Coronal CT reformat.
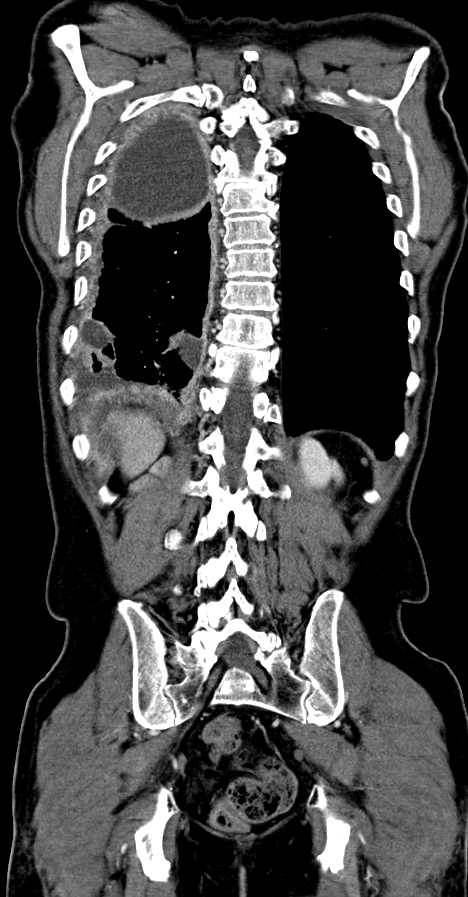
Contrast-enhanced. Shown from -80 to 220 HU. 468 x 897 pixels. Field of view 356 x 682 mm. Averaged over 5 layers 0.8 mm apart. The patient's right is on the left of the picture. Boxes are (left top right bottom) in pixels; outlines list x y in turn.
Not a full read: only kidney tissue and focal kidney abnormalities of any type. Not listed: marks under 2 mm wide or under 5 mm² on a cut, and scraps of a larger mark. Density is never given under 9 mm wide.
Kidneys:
The right kidney is not seen on this cut. Left kidney tissue: outline (305 437 311 437 317 440 325 449 328 455 336 460 343 472 343 480 340 485 332 481 325 491 320 489 314 489 308 486 301 472 299 459 301 442).